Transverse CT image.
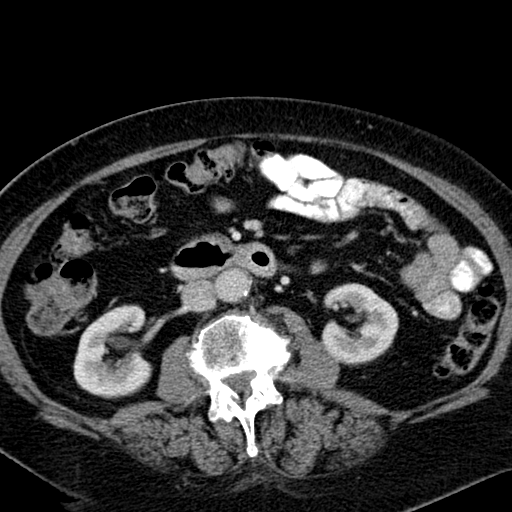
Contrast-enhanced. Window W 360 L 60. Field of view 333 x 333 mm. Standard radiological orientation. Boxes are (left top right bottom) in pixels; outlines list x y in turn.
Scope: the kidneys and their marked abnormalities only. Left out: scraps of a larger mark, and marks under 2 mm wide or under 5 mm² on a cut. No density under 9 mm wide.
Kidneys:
Right kidney tissue: (72 304 153 399). The left renal parenchyma is at (321 281 401 365).
No focal lesion is recorded in either kidney on this cut.